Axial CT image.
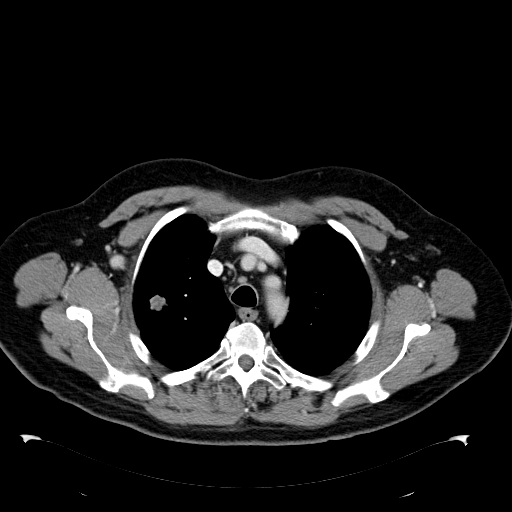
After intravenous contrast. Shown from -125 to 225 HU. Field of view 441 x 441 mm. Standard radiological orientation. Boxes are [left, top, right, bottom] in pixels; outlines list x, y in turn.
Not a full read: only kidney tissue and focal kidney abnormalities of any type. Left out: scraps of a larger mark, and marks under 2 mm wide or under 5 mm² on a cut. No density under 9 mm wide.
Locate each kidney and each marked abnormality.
The slice lies above the level of the kidneys, by about 19 cm; no kidney tissue is cut.